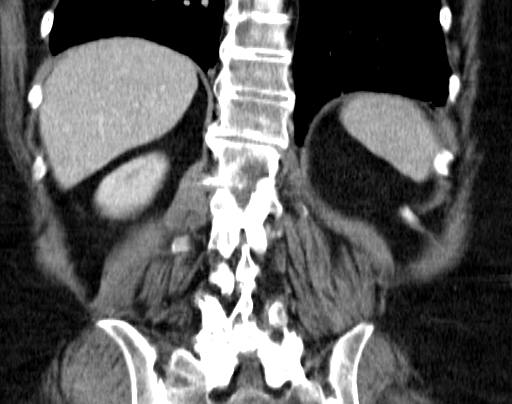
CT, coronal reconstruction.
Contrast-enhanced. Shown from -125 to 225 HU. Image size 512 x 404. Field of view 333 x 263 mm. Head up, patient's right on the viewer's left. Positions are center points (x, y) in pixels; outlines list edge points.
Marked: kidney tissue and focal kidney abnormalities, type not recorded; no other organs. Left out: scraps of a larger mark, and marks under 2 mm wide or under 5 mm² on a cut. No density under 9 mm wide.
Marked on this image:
Right kidney tissue: outline (150, 154) (160, 155) (165, 159) (166, 173) (160, 186) (154, 193) (148, 205) (125, 219) (113, 219) (105, 214) (97, 205) (96, 201) (98, 188) (103, 179) (121, 164) (126, 163) (131, 159). The left kidney is not seen on this cut.
No focal abnormality is marked in the right kidney on this image.